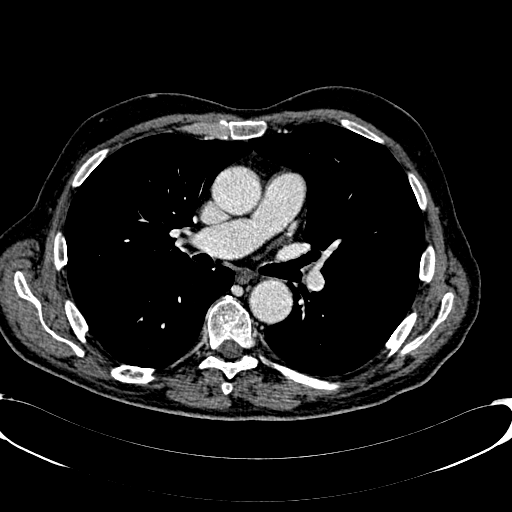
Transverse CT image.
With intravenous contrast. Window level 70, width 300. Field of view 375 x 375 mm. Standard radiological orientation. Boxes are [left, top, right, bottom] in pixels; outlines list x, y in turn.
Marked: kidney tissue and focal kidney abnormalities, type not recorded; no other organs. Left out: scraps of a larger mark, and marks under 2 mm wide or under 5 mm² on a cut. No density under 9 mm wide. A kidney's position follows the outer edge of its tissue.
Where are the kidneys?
No kidney is on this slice, which lies roughly 15 cm above the level of the kidneys.
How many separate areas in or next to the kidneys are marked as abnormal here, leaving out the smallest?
None.